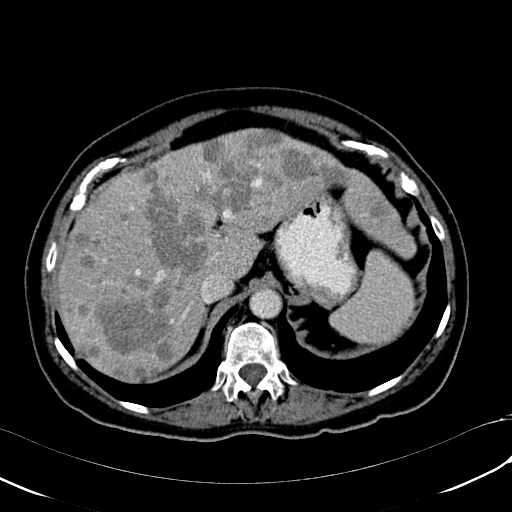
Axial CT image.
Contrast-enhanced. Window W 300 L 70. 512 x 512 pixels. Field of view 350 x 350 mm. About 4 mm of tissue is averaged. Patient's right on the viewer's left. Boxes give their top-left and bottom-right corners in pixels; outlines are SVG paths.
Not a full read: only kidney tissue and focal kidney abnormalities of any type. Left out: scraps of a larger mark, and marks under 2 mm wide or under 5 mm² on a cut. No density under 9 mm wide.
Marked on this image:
No kidney is on this slice, which lies less than 3 cm above the level of the kidneys.